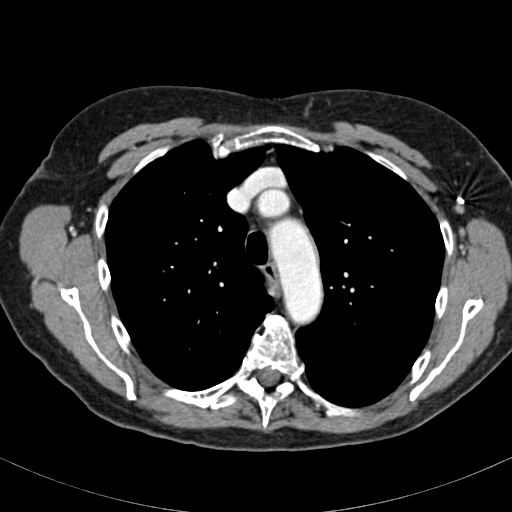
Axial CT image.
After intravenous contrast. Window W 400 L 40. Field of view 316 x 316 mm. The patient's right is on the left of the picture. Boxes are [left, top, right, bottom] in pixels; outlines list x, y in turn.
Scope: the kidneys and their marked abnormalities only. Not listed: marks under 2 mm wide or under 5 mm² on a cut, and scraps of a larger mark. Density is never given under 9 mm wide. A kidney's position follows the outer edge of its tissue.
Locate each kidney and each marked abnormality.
The slice lies above the level of the kidneys, by about 13 cm; no kidney tissue is cut.